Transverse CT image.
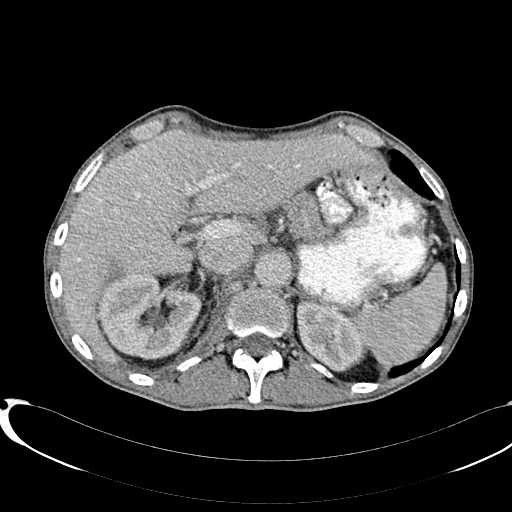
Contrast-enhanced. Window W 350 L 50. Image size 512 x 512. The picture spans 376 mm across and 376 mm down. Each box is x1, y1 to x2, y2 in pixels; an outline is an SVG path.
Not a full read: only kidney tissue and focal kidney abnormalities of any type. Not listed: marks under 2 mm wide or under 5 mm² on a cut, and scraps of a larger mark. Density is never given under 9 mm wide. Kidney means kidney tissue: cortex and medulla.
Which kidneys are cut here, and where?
Right kidney tissue: outline M133 274H143L148 276L150 274L151 276L152 275L154 280L157 281L159 287L158 293L152 298L149 303L148 309L142 316V319L145 324H161L163 322V320L172 311V309L169 306H167V300L169 299L173 291H187L188 293L195 294L199 298L200 304L202 305V308L200 309L199 316L197 317L191 331L189 332L187 342L176 353L167 355L166 357H162L157 360H146L145 358L136 357L135 355H129L125 353L110 338L109 333L106 330L105 324L103 323L101 316L99 315V305L101 304L102 295L114 281H119L120 279L126 278L127 276Z. Left kidney tissue: outline M301 301H311L313 303L327 305L333 308L334 311L351 322L354 328L362 336L364 343V353L360 360L350 369L339 372L331 369L315 357H313L306 350L298 329L297 308Z, cut through its upper pole.
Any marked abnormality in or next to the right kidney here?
No. The right kidney shows no marked abnormality here.
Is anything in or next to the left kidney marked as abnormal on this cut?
No. No focal abnormality is marked in the left kidney on this image.